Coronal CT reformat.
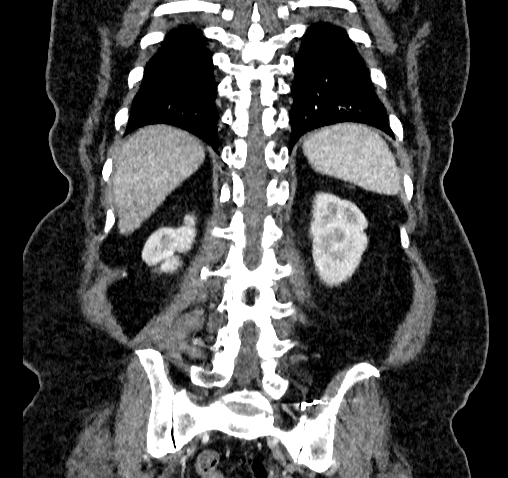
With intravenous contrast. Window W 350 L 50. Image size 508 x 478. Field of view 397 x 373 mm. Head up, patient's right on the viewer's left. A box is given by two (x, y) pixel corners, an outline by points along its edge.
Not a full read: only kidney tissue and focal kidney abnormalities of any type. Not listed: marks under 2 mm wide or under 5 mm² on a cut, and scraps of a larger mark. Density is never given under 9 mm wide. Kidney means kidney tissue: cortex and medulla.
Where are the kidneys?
Right kidney tissue: outline (188, 216) (193, 216) (195, 218) (195, 237) (193, 239) (193, 242) (186, 251) (178, 252) (175, 255) (177, 257) (181, 259) (178, 267) (175, 269) (162, 269) (158, 266) (148, 266) (143, 261) (142, 258) (143, 248) (146, 245) (148, 238) (161, 227) (179, 228) (185, 225) (186, 218). Left kidney tissue: outline (320, 193) (329, 193) (331, 195) (339, 197) (342, 200) (352, 202) (362, 212) (367, 222) (365, 231) (367, 246) (365, 253) (362, 256) (356, 270) (350, 278) (337, 284) (327, 283) (320, 278) (316, 270) (316, 265) (312, 252) (311, 223) (314, 220) (315, 200) (317, 195).
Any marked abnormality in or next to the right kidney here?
No. No focal lesion is recorded in the right kidney on this cut.
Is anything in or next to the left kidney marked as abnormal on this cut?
No. No focal abnormality is marked in the left kidney on this image.